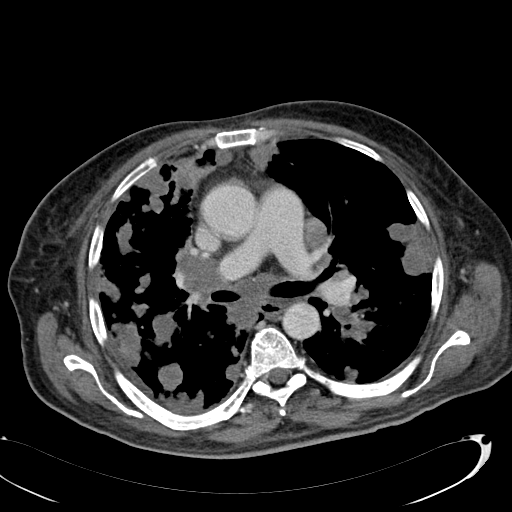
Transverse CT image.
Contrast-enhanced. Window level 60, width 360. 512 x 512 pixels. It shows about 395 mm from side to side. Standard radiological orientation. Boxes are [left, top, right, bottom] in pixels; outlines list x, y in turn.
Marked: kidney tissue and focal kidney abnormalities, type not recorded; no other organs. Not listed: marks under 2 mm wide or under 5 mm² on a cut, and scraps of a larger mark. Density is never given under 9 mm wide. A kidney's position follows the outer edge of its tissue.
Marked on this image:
This slice is about 14 cm above the level of the kidneys and shows no kidney.